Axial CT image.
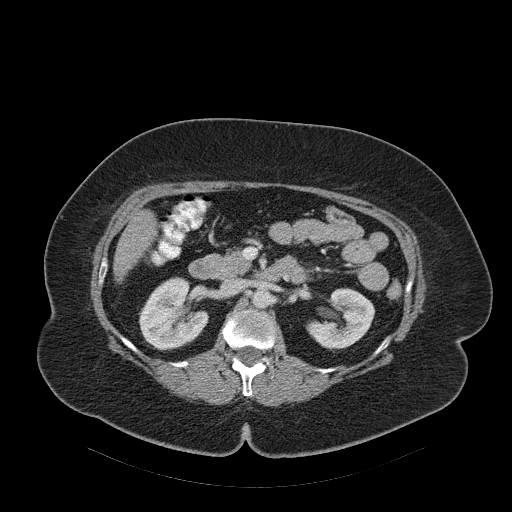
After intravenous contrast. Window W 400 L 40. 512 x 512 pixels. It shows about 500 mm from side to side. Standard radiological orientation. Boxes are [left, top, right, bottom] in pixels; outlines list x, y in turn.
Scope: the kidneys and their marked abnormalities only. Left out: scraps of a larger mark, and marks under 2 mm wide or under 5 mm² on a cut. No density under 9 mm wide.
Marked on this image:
The right renal parenchyma is at [138, 277, 209, 350], cut through its middle third. The left renal parenchyma is at [307, 287, 376, 350], cut through its middle third.
No focal abnormality is marked in either kidney on this image.